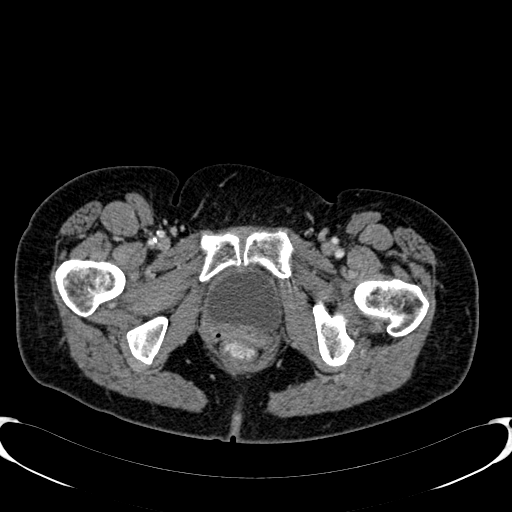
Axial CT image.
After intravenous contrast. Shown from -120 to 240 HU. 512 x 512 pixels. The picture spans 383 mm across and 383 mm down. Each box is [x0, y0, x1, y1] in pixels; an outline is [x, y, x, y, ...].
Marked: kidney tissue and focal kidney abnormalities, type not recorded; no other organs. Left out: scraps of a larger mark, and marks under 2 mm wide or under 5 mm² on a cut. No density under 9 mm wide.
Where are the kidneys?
The slice lies below the level of the kidneys, by about 18 cm; no kidney tissue is cut.
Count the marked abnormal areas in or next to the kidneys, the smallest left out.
None.